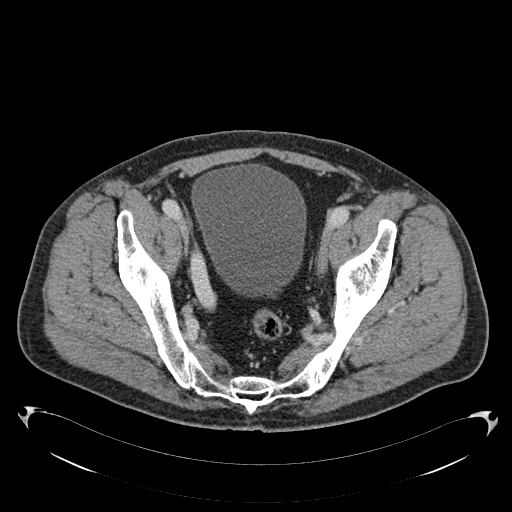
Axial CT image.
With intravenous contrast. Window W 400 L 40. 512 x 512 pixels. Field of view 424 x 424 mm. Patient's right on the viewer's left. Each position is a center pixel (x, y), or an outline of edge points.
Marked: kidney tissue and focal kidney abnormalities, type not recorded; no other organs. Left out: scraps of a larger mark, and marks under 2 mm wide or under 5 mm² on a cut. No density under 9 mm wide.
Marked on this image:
No kidney is on this slice, which lies about 13 cm below the level of the kidney.